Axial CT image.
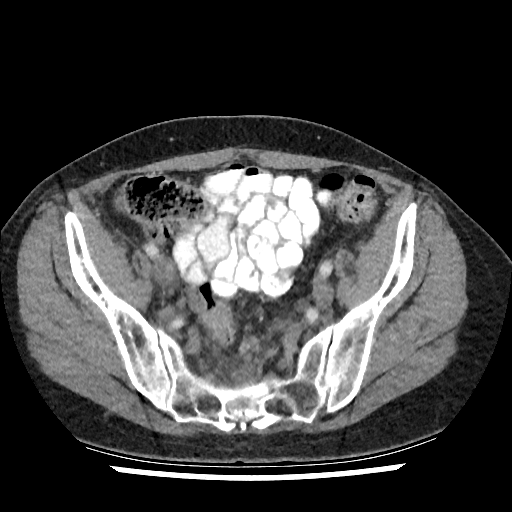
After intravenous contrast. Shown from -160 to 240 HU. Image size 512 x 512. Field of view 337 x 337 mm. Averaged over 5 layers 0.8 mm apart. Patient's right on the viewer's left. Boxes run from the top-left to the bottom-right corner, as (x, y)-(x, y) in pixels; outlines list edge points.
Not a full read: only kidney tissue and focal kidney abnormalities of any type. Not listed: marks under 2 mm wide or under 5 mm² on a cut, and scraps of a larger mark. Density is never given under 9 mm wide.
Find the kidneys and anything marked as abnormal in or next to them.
This slice is about 11 cm below the level of the kidneys and shows no kidney.